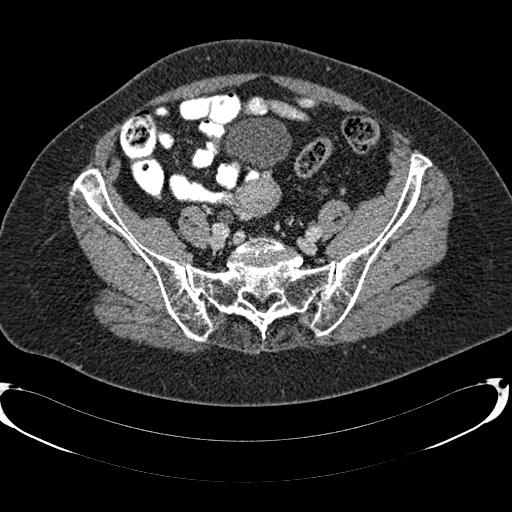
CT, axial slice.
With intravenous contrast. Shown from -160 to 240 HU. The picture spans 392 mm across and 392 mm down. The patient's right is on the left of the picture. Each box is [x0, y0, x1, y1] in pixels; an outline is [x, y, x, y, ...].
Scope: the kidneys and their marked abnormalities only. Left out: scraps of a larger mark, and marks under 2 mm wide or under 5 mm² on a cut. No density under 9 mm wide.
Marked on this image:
No kidney is on this slice, which lies about 7 cm below the level of the kidneys.